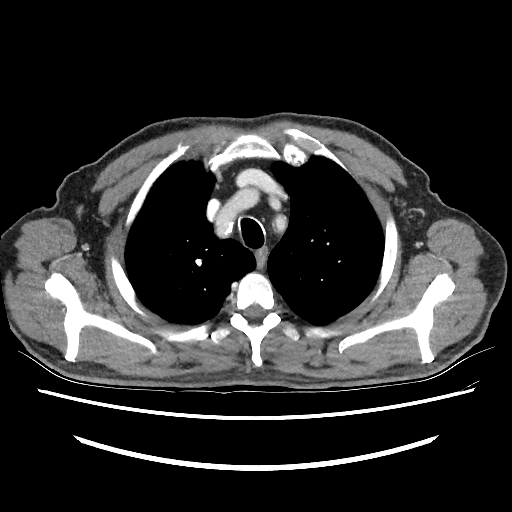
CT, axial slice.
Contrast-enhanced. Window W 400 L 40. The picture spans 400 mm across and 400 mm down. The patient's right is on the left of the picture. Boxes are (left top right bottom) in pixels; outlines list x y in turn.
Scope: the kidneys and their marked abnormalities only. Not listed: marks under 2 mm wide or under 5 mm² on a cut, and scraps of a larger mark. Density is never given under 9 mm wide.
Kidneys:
No kidney is on this slice, which lies about 20 cm above the level of the kidneys.